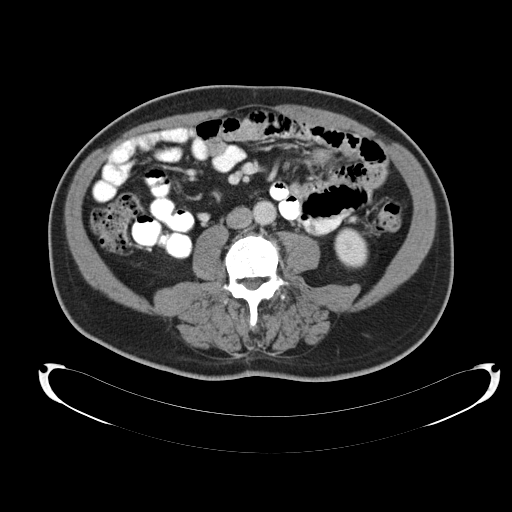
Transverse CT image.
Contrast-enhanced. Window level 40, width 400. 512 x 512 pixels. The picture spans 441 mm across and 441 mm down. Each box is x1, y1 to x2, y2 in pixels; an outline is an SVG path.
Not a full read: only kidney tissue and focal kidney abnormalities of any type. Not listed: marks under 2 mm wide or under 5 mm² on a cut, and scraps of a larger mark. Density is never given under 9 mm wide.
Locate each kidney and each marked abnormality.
No right kidney on this image. Left kidney x1=334 y1=227 x2=369 y2=269; the slice crosses its lower pole.
The left kidney shows no marked lesion here.